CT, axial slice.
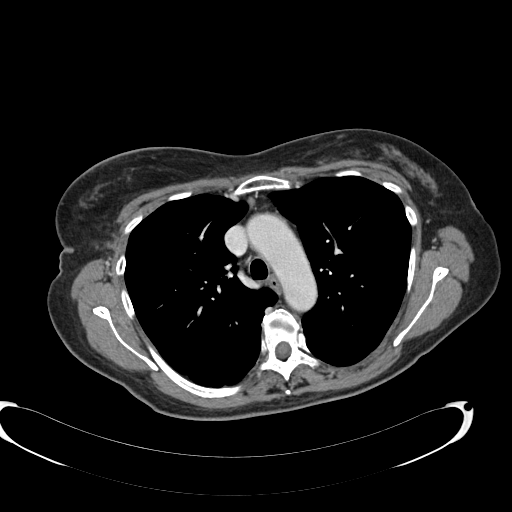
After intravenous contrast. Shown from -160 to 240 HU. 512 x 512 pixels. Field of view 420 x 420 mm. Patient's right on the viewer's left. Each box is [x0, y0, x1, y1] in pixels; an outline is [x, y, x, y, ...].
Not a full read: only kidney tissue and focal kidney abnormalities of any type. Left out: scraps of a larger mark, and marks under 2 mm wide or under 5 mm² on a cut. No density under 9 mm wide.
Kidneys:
The slice lies above the level of the kidneys, by about 18 cm; no kidney tissue is cut.